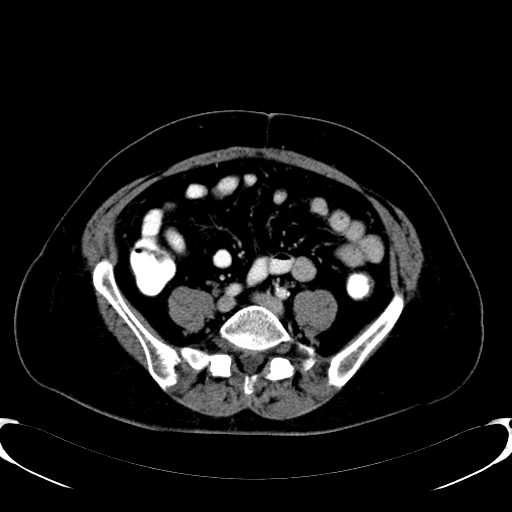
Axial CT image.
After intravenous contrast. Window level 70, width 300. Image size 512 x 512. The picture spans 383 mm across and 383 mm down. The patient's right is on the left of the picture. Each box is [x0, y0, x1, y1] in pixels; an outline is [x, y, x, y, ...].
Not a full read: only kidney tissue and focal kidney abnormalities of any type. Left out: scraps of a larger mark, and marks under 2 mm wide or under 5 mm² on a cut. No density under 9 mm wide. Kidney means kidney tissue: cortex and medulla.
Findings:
The slice lies below the level of the kidneys, by roughly 4 cm; no kidney tissue is cut.